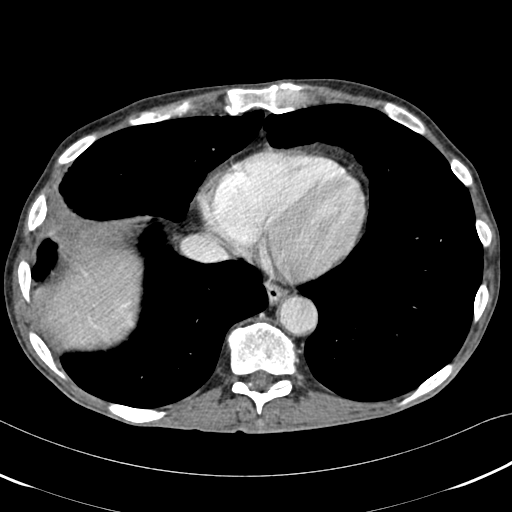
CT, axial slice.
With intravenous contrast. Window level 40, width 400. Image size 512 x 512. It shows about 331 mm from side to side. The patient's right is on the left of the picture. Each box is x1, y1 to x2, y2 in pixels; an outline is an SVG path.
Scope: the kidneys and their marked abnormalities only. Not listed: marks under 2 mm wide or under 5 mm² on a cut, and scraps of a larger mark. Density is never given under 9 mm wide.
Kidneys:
The slice lies above the level of the kidneys, by roughly 4 cm; no kidney tissue is cut.